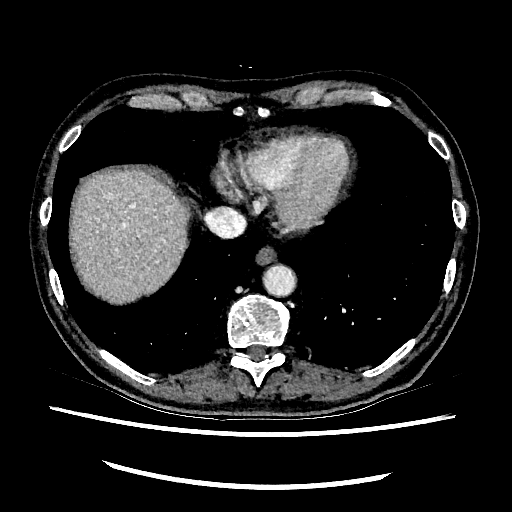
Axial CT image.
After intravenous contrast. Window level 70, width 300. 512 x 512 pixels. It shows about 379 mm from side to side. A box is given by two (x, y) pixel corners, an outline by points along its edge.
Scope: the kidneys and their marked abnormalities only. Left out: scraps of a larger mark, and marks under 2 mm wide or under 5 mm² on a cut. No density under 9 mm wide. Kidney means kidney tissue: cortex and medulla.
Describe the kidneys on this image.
This slice is about 6 cm above the level of the kidneys and shows no kidney.